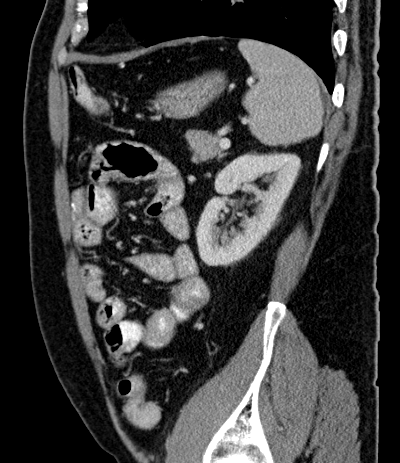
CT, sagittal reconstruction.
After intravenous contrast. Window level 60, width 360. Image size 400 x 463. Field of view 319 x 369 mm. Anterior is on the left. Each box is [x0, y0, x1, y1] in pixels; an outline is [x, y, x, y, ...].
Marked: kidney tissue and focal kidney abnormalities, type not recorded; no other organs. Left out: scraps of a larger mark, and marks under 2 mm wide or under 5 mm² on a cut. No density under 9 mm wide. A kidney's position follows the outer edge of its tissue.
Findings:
Left kidney tissue: outline [268, 153, 295, 154, 301, 162, 292, 188, 272, 227, 260, 240, 257, 246, 240, 261, 230, 263, 224, 266, 211, 266, 205, 264, 199, 254, 198, 243, 196, 241, 196, 230, 198, 227, 200, 217, 209, 201, 216, 196, 223, 197, 226, 201, 221, 211, 217, 224, 217, 227, 220, 230, 218, 241, 220, 244, 221, 244, 238, 234, 243, 229, 242, 220, 251, 216, 254, 213, 259, 203, 257, 196, 272, 181, 272, 180, 267, 176, 260, 176, 256, 179, 254, 183, 242, 185, 236, 191, 229, 195, 221, 195, 215, 189, 215, 179, 228, 164, 242, 155, 259, 155].
The left kidney shows no marked focal lesion here.